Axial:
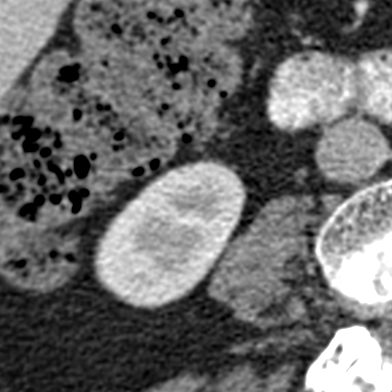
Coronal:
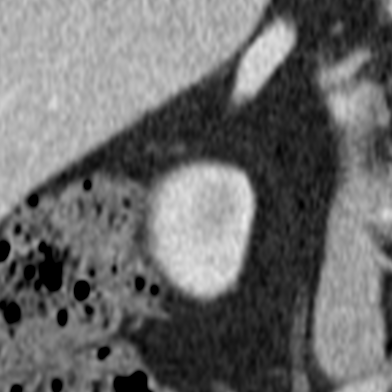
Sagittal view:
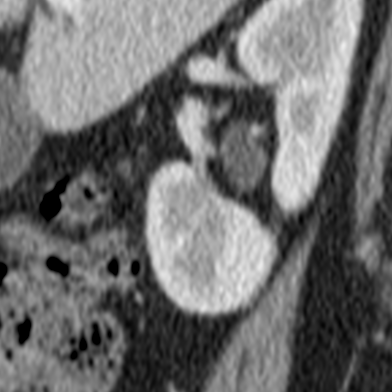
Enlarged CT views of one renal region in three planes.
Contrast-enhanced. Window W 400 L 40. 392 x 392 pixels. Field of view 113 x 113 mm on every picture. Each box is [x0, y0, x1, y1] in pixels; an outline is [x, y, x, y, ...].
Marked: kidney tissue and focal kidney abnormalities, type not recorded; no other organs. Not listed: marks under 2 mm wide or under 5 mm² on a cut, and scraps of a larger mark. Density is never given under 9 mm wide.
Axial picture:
The right renal parenchyma is at [93, 157, 247, 311], cut through its lower pole.
The right kidney shows no marked focal lesion here.
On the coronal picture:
Right kidney [146, 159, 258, 304].
No focal lesion is recorded in the right kidney on this cut.
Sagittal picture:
Right kidney tissue: in two parts, outline [169, 162, 200, 163, 205, 184, 231, 202, 240, 204, 248, 209, 272, 236, 271, 263, 260, 284, 242, 306, 222, 316, 202, 318, 176, 307, 172, 300, 165, 295, 153, 267, 147, 242, 147, 200, 158, 174] and outline [269, 0, 361, 0, 362, 3, 358, 45, 349, 71, 344, 107, 337, 122, 330, 150, 325, 157, 319, 180, 309, 197, 304, 203, 294, 209, 286, 208, 278, 202, 274, 187, 278, 137, 273, 87, 269, 84, 257, 83, 248, 78, 239, 61, 236, 46, 239, 33, 250, 18].
No focal lesion is recorded in the right kidney on this cut.